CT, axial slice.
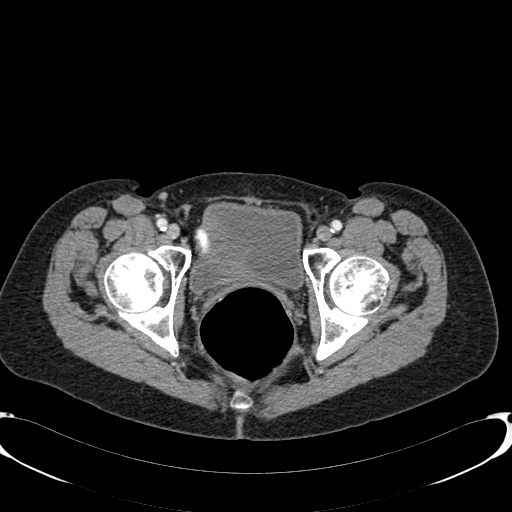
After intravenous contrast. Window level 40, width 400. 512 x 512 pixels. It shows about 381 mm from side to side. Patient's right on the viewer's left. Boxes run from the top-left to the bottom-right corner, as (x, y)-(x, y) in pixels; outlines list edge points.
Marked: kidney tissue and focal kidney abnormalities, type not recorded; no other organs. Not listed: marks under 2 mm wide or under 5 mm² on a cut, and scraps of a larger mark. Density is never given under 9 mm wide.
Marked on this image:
This slice is roughly 18 cm below the level of the kidneys and shows no kidney.